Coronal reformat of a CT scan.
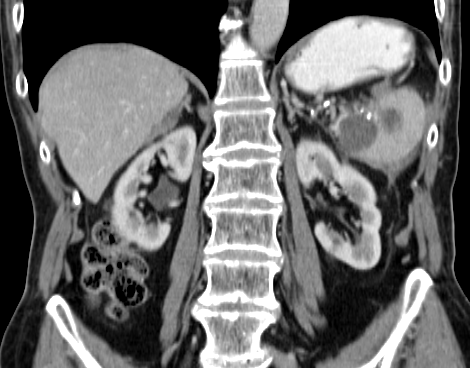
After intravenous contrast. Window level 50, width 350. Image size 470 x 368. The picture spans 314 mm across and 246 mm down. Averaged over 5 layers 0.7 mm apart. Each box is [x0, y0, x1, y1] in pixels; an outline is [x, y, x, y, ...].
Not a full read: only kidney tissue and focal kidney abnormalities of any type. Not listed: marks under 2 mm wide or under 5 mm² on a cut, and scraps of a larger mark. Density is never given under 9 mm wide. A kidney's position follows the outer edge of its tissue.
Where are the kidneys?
Right kidney tissue: outline [186, 127, 193, 130, 196, 135, 196, 154, 195, 159, 193, 161, 192, 172, 189, 178, 186, 181, 181, 182, 172, 175, 171, 169, 165, 164, 165, 152, 161, 149, 154, 155, 147, 167, 147, 170, 142, 174, 141, 180, 136, 190, 134, 207, 138, 209, 150, 222, 169, 222, 170, 225, 169, 235, 161, 248, 155, 252, 147, 252, 145, 250, 140, 249, 135, 244, 128, 243, 125, 241, 116, 229, 113, 217, 115, 189, 123, 173, 139, 154, 151, 145, 158, 143, 166, 135]. Left kidney tissue: outline [309, 141, 317, 142, 326, 147, 340, 161, 353, 168, 368, 180, 374, 188, 376, 193, 377, 207, 382, 216, 382, 224, 379, 231, 381, 240, 381, 258, 375, 267, 372, 267, 366, 272, 360, 272, 349, 265, 339, 263, 332, 254, 327, 253, 324, 250, 315, 233, 316, 224, 323, 222, 327, 226, 331, 227, 333, 231, 338, 232, 353, 244, 354, 244, 357, 241, 362, 229, 360, 225, 361, 211, 356, 204, 351, 202, 344, 195, 342, 188, 335, 180, 331, 178, 327, 178, 323, 180, 317, 179, 312, 182, 303, 182, 300, 179, 298, 173, 299, 163, 297, 157, 297, 149, 301, 144].
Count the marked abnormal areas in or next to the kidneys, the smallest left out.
One.
- Focal lesion of the left kidney, at [326, 252, 338, 263]; only its edge is cut here.
The right kidney shows no marked focal lesion here.